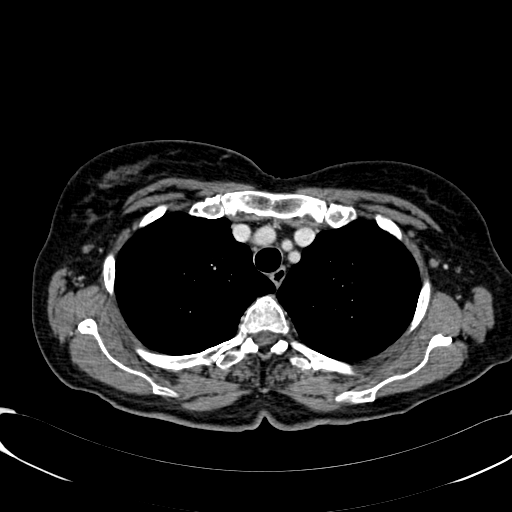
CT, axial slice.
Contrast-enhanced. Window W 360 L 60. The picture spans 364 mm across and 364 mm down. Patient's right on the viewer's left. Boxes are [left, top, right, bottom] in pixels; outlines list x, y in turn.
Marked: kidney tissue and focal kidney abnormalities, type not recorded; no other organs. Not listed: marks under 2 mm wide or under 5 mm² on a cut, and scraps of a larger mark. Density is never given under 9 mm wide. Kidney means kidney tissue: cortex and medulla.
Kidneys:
No kidney is on this slice, which lies roughly 24 cm above the level of the kidneys.